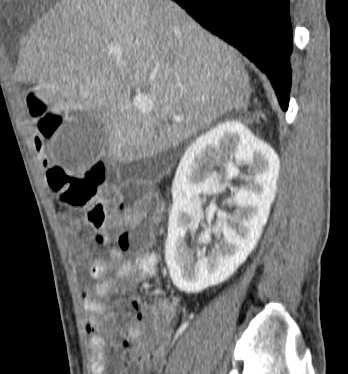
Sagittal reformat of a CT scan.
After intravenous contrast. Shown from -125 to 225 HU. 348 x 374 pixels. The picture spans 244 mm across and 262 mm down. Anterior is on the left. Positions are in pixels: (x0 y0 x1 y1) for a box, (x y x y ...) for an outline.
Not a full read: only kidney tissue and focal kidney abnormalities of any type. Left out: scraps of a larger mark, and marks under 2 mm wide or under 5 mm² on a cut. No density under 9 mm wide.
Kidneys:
The right renal parenchyma is at (163 118 282 297).
The right kidney shows no marked abnormality here.